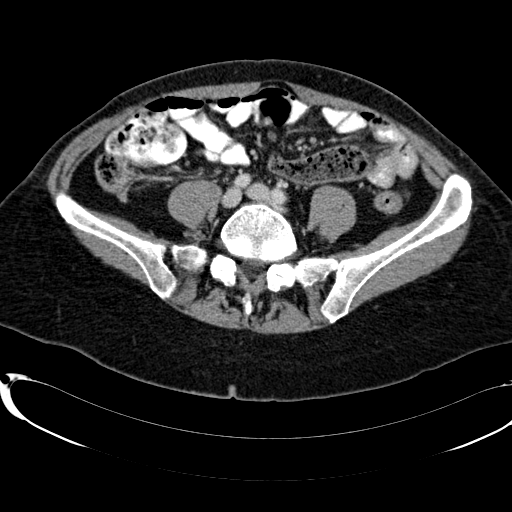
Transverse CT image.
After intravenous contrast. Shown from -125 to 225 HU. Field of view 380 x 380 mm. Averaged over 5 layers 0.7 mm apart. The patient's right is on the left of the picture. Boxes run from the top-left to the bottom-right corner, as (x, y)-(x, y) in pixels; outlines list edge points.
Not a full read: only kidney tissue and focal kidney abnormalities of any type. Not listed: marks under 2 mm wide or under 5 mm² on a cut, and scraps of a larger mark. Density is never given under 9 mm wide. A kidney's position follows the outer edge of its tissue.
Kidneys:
The slice lies below the level of the kidneys, by less than 3 cm; no kidney tissue is cut.